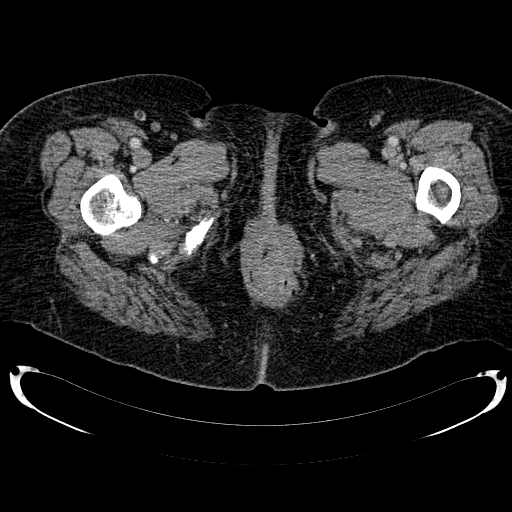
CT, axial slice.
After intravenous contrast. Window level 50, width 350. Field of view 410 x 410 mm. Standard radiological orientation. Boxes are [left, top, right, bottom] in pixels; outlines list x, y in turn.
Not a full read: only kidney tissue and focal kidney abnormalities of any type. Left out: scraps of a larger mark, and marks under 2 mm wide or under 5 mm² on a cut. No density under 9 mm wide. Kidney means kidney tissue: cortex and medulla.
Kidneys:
No kidney is on this slice, which lies about 22 cm below the level of the kidney.